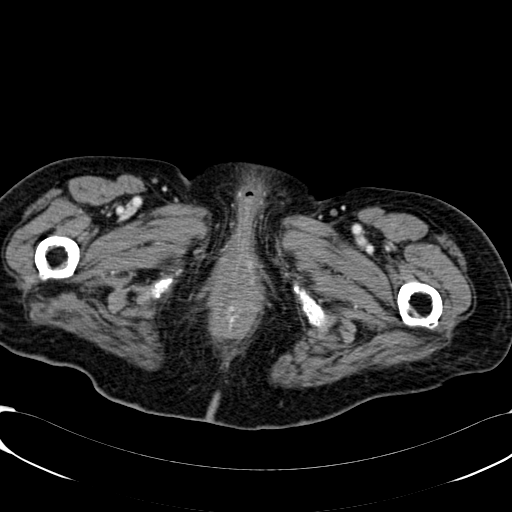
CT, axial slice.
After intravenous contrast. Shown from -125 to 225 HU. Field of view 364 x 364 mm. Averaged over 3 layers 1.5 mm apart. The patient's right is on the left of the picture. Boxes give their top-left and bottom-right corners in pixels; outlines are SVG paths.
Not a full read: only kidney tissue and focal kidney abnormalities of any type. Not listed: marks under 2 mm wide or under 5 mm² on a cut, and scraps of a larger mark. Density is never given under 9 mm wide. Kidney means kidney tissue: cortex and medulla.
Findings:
No kidney is on this slice, which lies about 22 cm below the level of the kidneys.